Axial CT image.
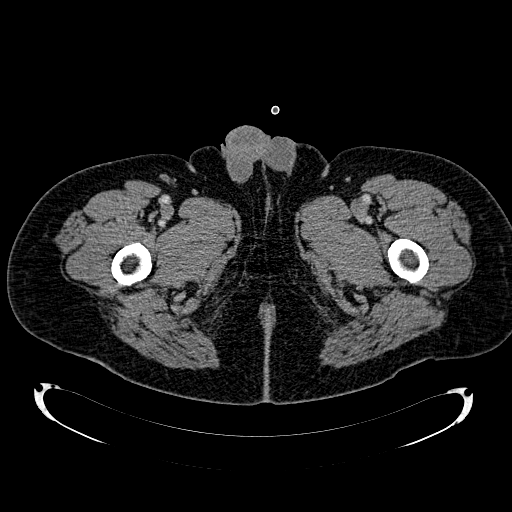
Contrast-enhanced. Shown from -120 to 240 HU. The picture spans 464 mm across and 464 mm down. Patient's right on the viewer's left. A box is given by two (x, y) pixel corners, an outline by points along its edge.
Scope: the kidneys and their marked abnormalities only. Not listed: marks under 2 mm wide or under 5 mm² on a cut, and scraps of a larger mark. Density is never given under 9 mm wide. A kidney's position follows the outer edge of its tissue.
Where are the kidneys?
The slice lies below the level of the kidneys, by about 27 cm; no kidney tissue is cut.
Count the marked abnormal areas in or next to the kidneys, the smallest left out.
None.